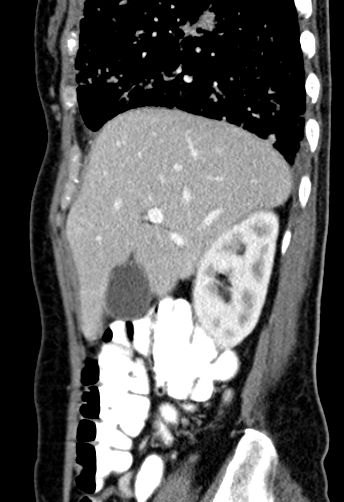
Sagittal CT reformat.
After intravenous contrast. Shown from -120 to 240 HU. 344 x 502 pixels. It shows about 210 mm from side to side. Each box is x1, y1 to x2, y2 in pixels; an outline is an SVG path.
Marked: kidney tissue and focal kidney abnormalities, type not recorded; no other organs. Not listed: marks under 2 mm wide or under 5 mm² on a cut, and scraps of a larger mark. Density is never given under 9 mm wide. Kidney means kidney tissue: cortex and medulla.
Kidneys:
Right kidney tissue: x1=191 y1=209 x2=281 y2=351.